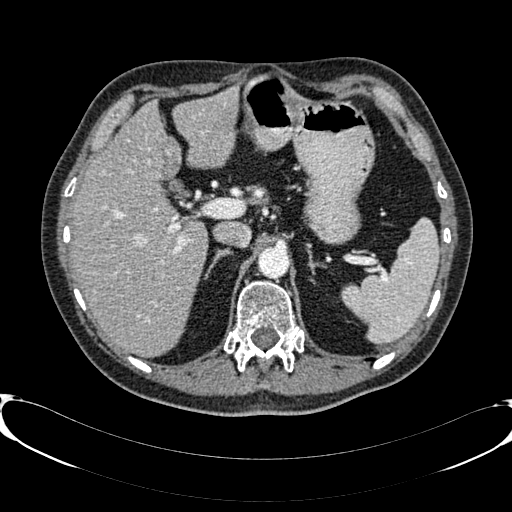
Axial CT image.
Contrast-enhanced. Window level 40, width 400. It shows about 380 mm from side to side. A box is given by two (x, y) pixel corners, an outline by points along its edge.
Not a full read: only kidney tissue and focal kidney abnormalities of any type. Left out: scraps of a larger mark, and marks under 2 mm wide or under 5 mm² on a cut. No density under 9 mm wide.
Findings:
This slice is less than 3 cm above the level of the kidneys and shows no kidney.